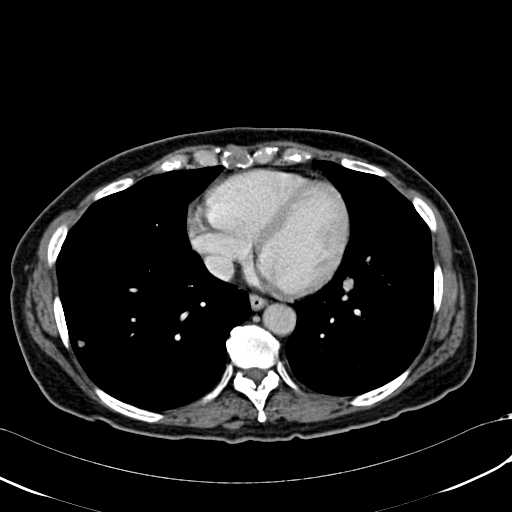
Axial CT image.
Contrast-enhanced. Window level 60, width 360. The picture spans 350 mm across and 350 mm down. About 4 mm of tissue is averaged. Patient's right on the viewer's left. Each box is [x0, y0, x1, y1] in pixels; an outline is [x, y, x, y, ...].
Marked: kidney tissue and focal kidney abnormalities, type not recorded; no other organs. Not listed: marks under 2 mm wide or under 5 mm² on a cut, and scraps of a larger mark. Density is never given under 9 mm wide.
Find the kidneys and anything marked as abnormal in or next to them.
This slice is roughly 9 cm above the level of the kidneys and shows no kidney.